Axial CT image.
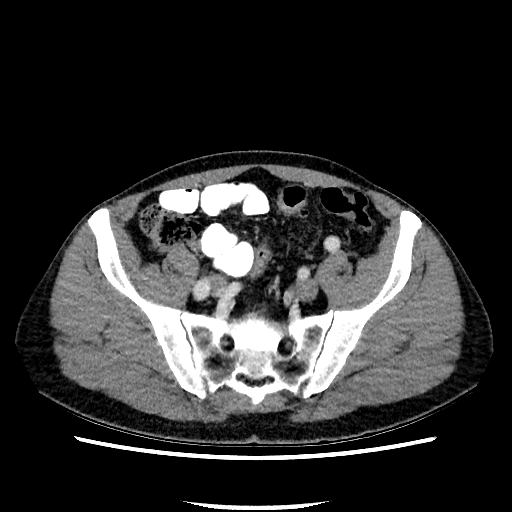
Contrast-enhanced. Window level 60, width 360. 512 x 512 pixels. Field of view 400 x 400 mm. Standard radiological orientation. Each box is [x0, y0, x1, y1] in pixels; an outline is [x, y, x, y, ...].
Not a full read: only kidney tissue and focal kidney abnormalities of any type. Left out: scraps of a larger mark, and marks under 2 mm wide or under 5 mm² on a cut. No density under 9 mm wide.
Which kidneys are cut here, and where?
No kidney is on this slice, which lies roughly 11 cm below the level of the kidneys.
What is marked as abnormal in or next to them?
None.